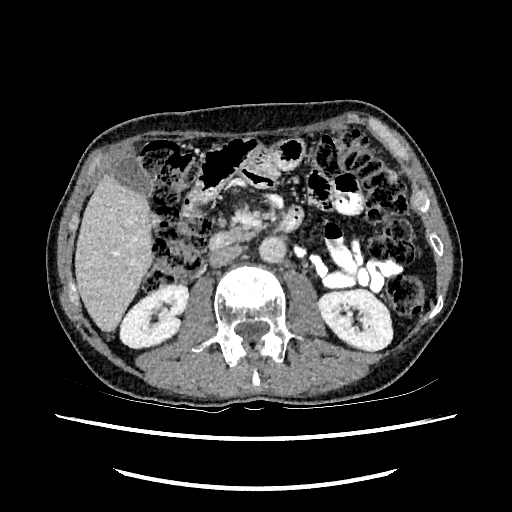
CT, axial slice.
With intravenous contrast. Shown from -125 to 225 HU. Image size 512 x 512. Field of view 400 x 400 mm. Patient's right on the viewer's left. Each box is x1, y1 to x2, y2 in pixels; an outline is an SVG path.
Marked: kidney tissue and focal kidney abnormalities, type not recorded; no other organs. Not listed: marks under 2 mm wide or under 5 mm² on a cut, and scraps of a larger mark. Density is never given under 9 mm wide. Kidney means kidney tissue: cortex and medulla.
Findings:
Right kidney tissue: x1=118 y1=284 x2=189 y2=349. Left kidney x1=317 y1=287 x2=394 y2=353, at the level of its lower third.
No abnormality is recorded in either kidney on this cut.